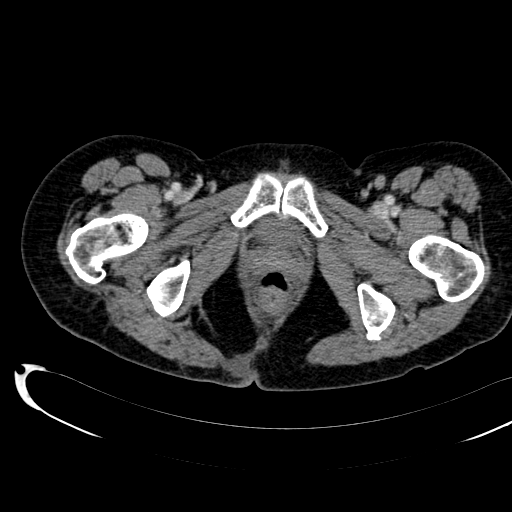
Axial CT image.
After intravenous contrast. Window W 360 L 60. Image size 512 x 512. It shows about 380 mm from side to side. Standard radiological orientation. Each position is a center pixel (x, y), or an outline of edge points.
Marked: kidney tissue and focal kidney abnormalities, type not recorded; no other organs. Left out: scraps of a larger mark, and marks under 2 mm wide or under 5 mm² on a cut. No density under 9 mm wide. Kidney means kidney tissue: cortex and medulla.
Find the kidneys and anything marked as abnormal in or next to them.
This slice is about 23 cm below the level of the kidneys and shows no kidney.